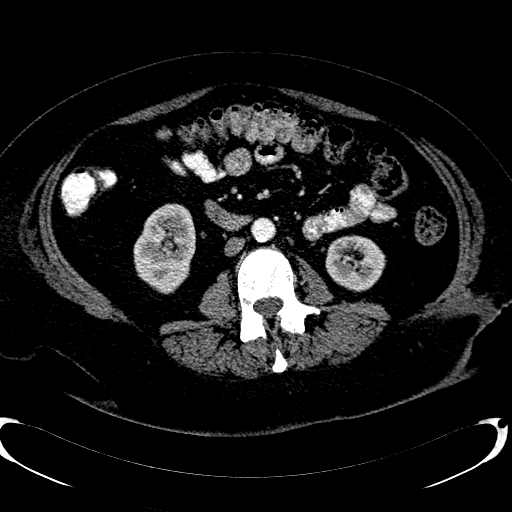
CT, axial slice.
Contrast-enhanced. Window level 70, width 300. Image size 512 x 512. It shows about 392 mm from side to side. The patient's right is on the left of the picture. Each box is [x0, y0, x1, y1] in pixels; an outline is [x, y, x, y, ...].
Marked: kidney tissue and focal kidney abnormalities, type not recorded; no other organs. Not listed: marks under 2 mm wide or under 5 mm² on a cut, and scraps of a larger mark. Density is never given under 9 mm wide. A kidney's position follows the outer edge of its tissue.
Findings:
Right kidney [132, 202, 197, 295]. Left kidney [324, 234, 386, 293]; the slice crosses its lower third.
No focal abnormality is marked in either kidney on this image.